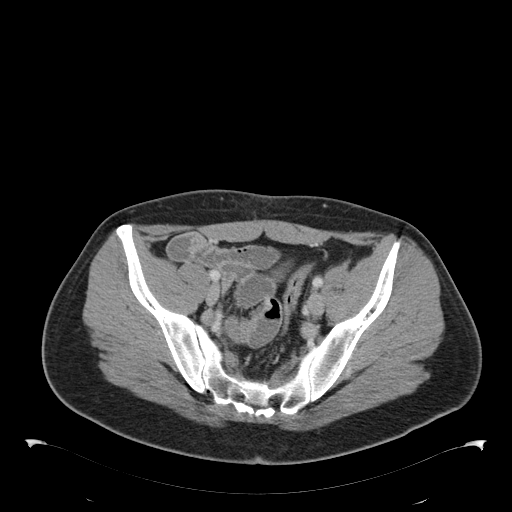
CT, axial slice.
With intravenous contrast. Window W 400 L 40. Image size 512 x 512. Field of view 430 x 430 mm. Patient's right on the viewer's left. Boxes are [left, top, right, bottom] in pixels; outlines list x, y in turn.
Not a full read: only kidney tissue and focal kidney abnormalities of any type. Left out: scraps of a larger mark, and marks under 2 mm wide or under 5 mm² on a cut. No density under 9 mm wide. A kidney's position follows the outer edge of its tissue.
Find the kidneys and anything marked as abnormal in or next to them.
This slice is roughly 13 cm below the level of the kidneys and shows no kidney.